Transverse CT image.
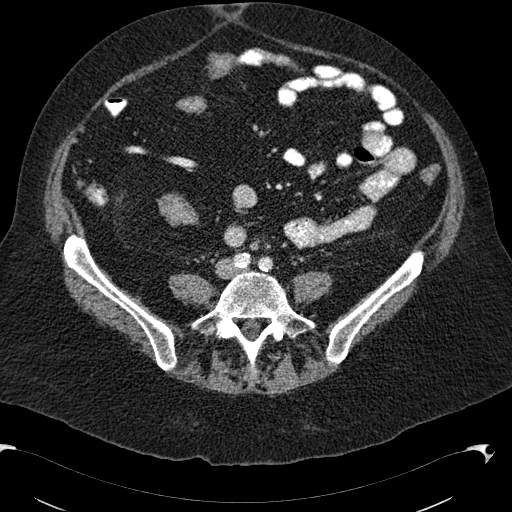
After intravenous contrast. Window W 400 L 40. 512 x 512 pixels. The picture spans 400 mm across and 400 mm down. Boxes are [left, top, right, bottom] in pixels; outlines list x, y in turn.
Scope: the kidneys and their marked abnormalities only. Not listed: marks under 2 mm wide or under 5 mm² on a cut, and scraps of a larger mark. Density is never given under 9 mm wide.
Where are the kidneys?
This slice is roughly 3 cm below the level of the kidneys and shows no kidney.
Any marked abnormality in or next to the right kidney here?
No.
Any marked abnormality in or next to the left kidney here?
No.